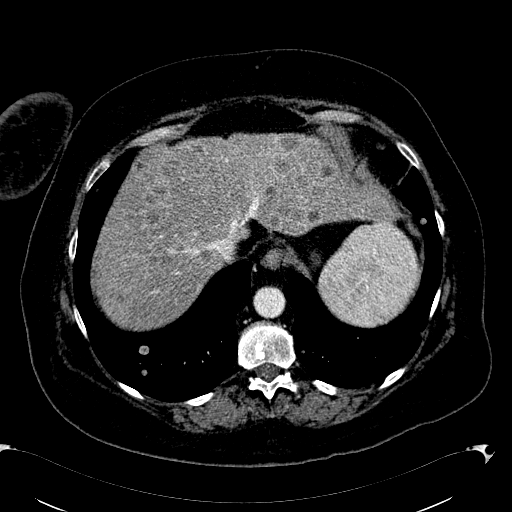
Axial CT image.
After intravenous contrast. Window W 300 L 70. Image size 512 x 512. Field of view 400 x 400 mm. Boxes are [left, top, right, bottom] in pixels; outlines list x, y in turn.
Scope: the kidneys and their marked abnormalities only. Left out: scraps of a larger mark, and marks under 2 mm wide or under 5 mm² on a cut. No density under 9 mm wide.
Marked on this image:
This slice is about 3 cm above the level of the kidneys and shows no kidney.